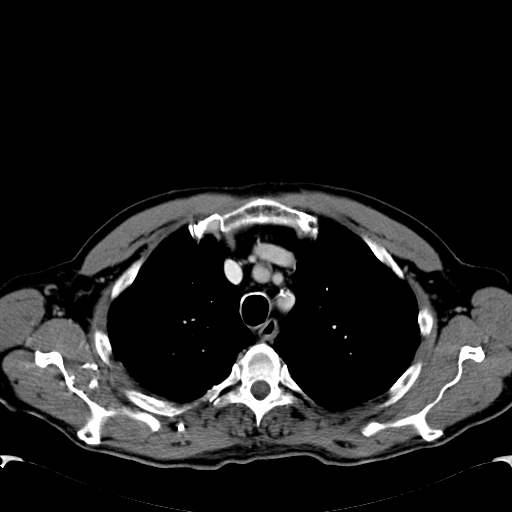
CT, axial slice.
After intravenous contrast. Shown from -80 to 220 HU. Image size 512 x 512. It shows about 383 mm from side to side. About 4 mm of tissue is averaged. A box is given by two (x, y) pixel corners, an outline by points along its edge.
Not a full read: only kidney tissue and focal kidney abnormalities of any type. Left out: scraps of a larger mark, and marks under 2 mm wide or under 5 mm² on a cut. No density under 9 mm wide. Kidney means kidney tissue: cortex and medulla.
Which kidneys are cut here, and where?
This slice is about 20 cm above the level of the kidneys and shows no kidney.
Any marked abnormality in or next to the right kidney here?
No.
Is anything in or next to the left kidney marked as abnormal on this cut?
No.